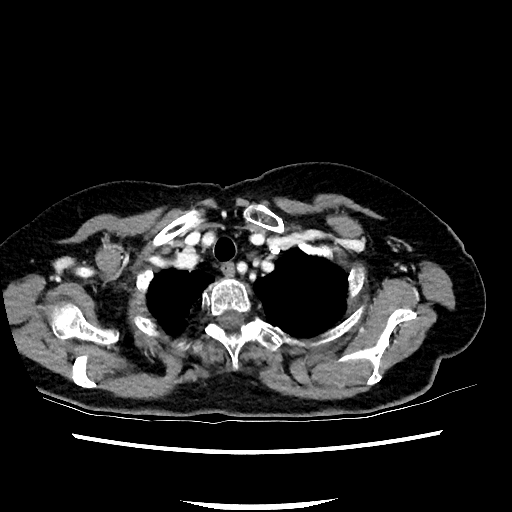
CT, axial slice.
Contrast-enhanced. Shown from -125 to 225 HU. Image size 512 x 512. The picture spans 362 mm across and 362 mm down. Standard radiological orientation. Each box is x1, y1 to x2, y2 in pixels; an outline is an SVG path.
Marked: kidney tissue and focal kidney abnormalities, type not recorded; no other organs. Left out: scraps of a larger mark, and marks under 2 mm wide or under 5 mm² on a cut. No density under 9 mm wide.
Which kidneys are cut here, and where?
The slice lies above the level of the kidneys, by roughly 25 cm; no kidney tissue is cut.
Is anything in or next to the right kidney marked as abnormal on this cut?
No.
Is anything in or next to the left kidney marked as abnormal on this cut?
No.